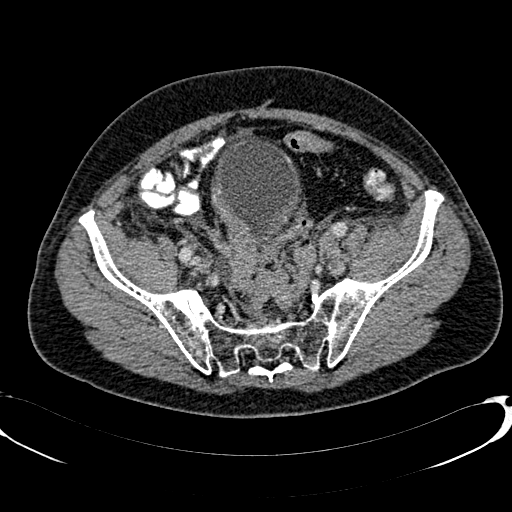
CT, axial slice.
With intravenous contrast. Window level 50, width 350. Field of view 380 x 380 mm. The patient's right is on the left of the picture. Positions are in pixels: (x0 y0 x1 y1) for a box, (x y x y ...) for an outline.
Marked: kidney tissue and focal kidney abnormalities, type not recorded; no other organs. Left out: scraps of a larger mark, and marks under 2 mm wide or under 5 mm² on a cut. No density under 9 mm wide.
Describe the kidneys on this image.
This slice is roughly 10 cm below the level of the kidneys and shows no kidney.